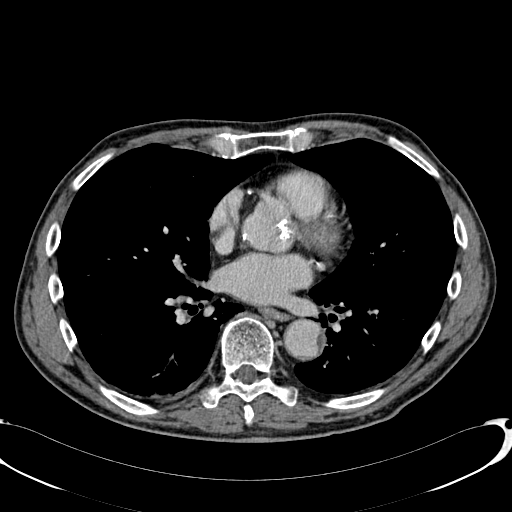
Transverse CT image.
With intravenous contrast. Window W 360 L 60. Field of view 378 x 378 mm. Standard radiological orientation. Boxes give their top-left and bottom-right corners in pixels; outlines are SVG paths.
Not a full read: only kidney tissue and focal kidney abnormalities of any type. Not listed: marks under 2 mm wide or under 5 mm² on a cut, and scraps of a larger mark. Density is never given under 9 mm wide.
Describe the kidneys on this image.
No kidney is on this slice, which lies about 13 cm above the level of the kidneys.